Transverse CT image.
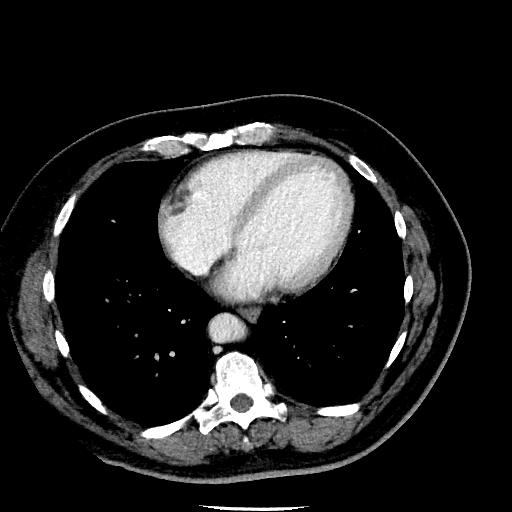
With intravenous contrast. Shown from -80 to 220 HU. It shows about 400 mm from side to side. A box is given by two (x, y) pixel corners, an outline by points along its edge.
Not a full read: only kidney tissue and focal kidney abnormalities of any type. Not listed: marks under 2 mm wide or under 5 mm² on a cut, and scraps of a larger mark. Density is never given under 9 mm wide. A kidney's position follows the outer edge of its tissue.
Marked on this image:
No kidney is on this slice, which lies about 6 cm above the level of the kidney.